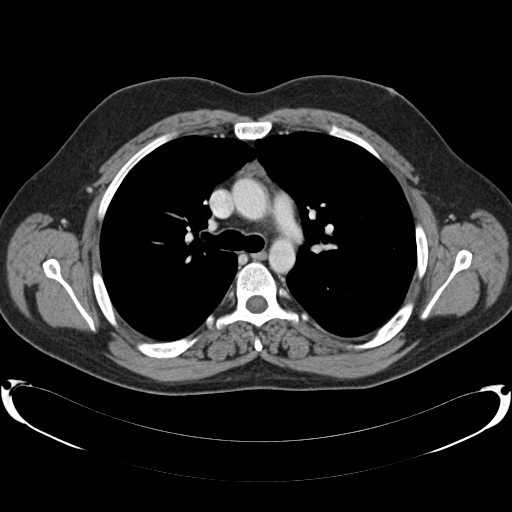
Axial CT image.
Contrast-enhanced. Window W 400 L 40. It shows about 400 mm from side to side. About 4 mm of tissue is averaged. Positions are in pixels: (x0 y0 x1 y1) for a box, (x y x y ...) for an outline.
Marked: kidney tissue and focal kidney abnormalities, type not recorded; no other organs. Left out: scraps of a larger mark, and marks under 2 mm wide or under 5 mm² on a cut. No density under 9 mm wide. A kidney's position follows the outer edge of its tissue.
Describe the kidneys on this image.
This slice is roughly 19 cm above the level of the kidneys and shows no kidney.